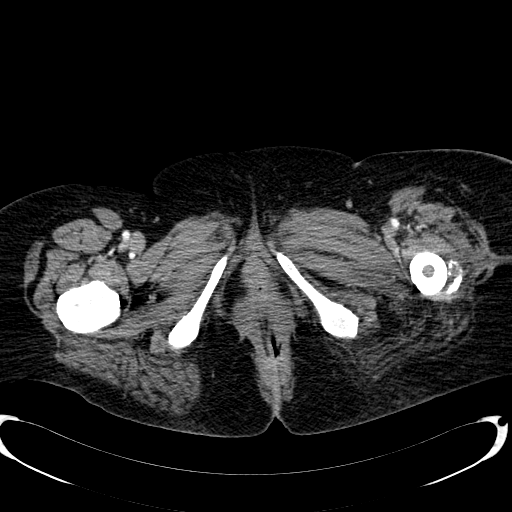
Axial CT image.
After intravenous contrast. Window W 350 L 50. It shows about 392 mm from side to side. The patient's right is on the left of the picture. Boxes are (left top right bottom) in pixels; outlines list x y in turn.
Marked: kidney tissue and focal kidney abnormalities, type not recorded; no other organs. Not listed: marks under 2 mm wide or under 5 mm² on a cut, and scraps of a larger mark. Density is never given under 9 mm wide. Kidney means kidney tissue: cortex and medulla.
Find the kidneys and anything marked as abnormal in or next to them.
The slice lies below the level of the kidneys, by about 24 cm; no kidney tissue is cut.